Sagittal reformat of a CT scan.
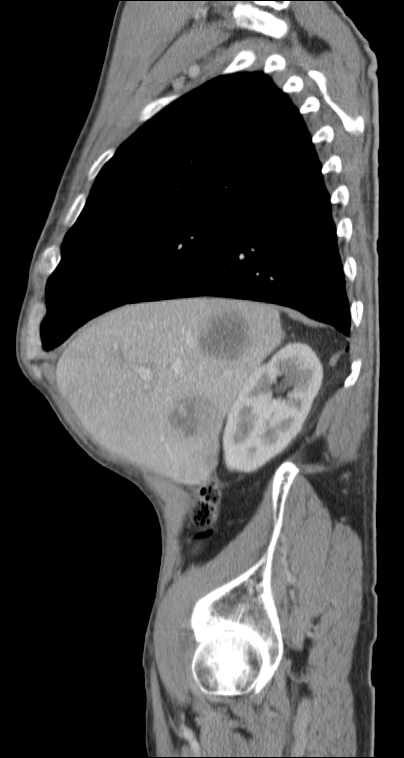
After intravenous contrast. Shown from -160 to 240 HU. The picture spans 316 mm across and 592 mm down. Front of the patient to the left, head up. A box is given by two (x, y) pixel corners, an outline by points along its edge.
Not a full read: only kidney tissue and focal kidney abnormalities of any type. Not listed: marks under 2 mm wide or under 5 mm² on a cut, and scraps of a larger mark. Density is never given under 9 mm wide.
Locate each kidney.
The right renal parenchyma is at (221, 340)-(324, 474).
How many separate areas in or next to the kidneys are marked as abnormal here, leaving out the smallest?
None.
The right kidney shows no marked lesion here.